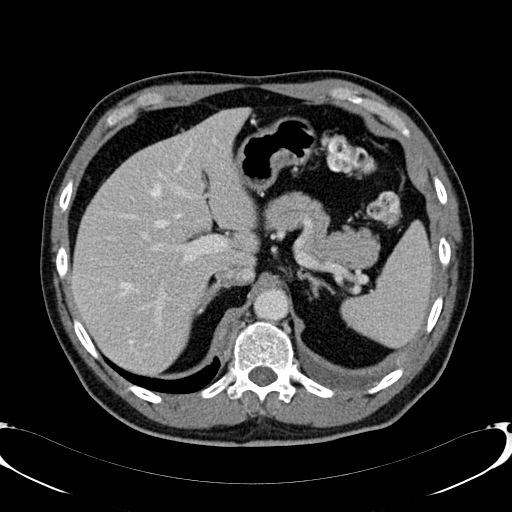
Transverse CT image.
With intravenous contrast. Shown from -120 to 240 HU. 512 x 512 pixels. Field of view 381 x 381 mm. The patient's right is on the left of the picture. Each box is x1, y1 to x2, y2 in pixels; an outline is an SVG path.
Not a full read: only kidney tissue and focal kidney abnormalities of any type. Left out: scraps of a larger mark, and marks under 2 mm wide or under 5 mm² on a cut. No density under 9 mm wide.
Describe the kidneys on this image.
No kidney is on this slice, which lies less than 3 cm above the level of the kidneys.